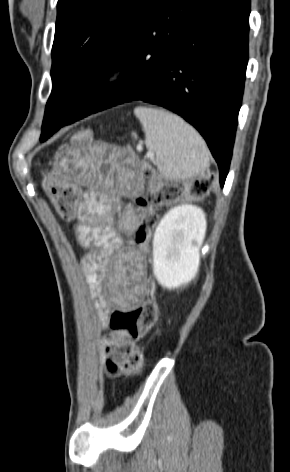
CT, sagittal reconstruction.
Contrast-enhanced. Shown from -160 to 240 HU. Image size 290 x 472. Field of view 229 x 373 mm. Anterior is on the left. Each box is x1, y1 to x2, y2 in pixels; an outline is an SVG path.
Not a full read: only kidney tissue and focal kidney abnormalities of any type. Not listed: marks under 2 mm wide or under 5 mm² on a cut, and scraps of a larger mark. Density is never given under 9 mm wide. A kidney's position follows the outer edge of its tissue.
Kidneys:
Left kidney tissue: x1=151 y1=203 x2=207 y2=290.
- The left kidney has a focal abnormality of 6 x 6 mm, posterior part, at x1=190 y1=238 x2=199 y2=248.